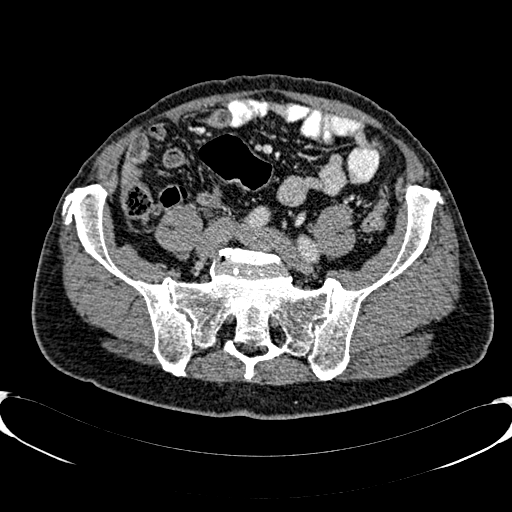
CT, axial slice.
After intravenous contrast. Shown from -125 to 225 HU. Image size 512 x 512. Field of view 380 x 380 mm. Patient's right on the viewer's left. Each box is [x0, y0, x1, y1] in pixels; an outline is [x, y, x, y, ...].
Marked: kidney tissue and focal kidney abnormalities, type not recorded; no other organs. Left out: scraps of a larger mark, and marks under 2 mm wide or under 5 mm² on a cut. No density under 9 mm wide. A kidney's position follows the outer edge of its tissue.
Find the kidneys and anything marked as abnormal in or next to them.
No kidney is on this slice, which lies about 6 cm below the level of the kidneys.